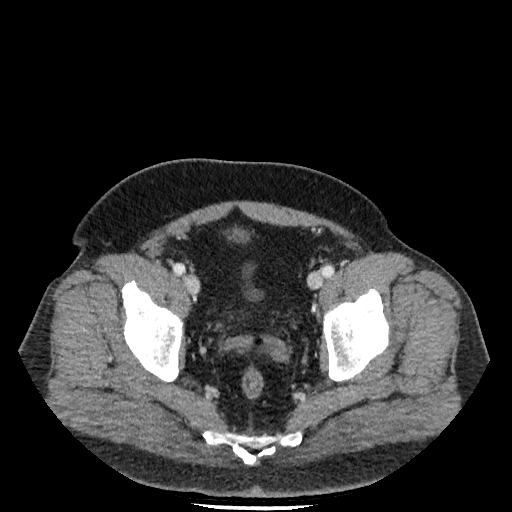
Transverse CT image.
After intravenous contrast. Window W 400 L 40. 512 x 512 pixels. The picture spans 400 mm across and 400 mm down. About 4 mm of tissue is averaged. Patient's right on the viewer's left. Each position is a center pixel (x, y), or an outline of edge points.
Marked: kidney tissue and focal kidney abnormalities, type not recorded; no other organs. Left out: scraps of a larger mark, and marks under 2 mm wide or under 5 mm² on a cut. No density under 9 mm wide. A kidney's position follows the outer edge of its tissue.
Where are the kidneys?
The slice lies below the level of the kidney, by roughly 13 cm; no kidney tissue is cut.
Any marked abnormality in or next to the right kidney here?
No.
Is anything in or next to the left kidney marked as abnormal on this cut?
No.